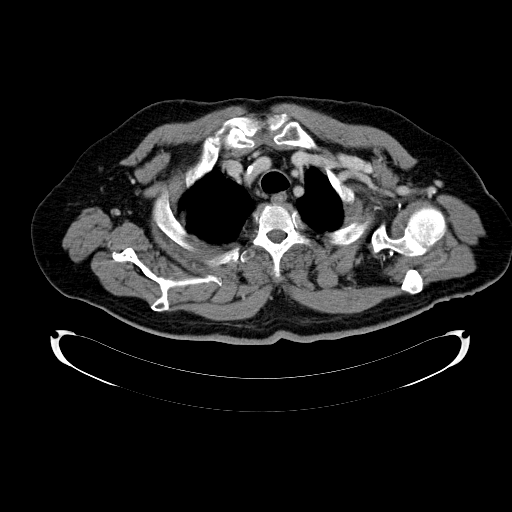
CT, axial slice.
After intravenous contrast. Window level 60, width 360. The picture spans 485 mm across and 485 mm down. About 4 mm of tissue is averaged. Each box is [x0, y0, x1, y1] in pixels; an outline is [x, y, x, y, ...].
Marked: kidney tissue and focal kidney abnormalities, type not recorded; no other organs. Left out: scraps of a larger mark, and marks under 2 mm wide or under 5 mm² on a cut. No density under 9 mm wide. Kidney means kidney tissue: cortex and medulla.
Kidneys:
The slice lies above the level of the kidneys, by roughly 24 cm; no kidney tissue is cut.